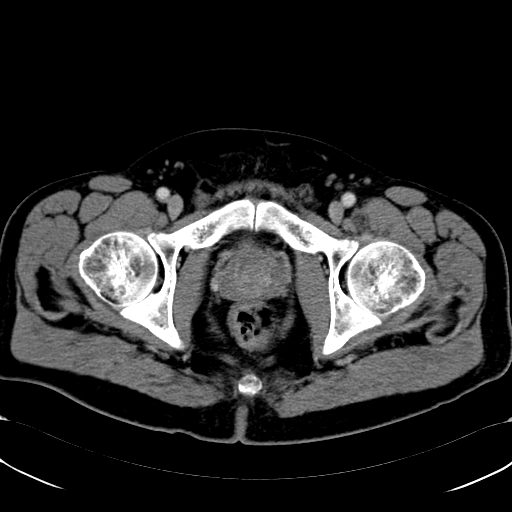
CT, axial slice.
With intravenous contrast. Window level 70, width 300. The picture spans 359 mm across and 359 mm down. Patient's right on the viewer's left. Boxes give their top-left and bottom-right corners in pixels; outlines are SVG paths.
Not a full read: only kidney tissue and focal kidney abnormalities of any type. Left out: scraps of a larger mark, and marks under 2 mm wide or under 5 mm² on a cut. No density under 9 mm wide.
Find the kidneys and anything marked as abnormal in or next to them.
This slice is about 16 cm below the level of the kidneys and shows no kidney.